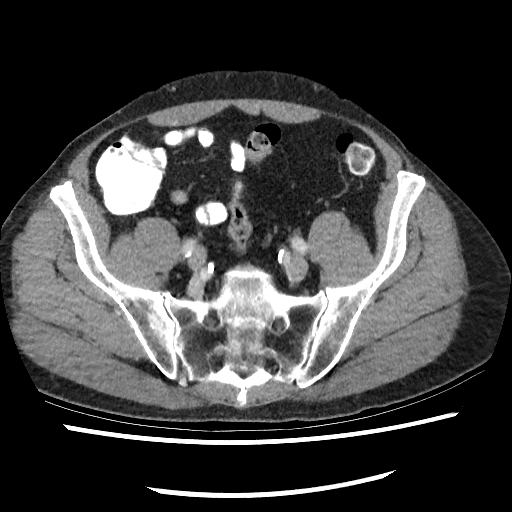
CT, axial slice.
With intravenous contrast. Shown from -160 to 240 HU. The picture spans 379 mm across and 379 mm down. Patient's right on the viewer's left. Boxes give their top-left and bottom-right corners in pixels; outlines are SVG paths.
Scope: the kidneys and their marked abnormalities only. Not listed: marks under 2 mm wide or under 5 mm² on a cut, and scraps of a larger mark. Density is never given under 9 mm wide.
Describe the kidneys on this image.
No kidney is on this slice, which lies roughly 11 cm below the level of the kidneys.